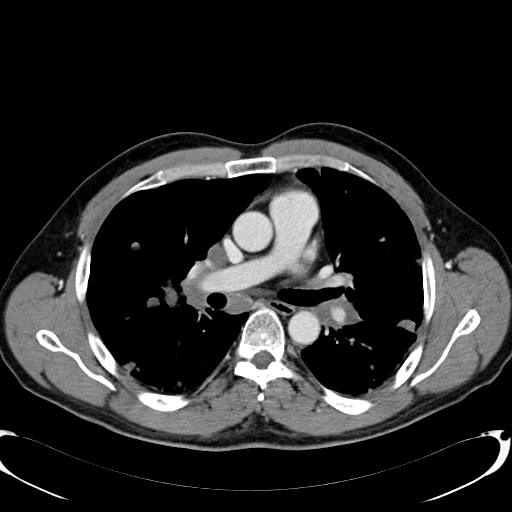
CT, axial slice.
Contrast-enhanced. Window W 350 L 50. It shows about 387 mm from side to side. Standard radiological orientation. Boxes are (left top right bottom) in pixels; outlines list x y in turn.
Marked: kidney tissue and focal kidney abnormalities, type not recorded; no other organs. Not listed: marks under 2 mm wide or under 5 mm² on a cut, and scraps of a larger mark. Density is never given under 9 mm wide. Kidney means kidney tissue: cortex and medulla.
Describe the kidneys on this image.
The slice lies above the level of the kidney, by roughly 14 cm; no kidney tissue is cut.